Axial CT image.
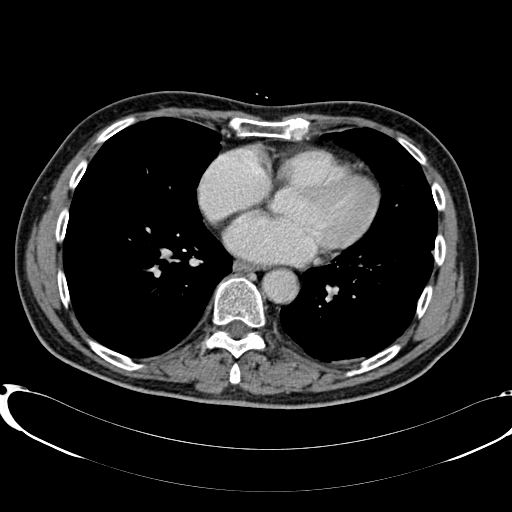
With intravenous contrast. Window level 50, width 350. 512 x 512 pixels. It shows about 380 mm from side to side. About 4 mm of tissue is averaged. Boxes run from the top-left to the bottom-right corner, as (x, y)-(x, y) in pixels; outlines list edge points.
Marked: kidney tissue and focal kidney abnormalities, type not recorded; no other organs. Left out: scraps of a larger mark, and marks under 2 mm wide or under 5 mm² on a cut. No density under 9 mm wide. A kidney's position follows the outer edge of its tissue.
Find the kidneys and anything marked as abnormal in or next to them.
No kidney is on this slice, which lies roughly 14 cm above the level of the kidney.